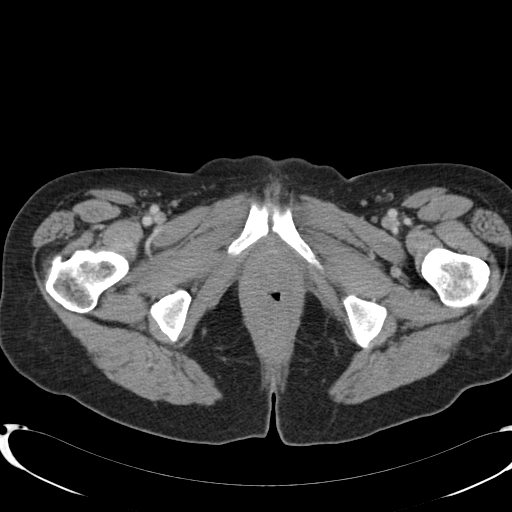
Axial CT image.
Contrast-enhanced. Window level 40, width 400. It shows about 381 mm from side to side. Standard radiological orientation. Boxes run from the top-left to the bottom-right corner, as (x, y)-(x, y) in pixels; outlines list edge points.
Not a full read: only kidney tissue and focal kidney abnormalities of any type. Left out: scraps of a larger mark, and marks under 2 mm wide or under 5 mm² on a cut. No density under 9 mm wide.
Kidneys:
No kidney is on this slice, which lies roughly 20 cm below the level of the kidneys.